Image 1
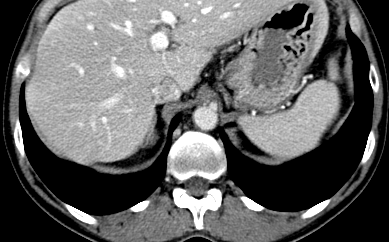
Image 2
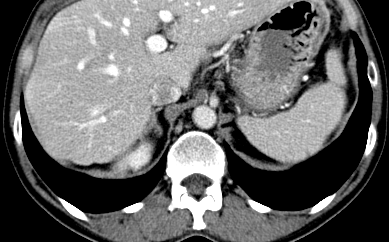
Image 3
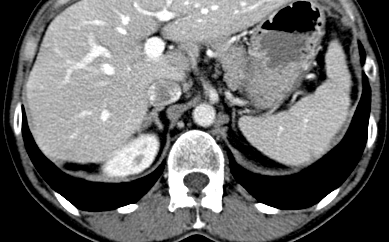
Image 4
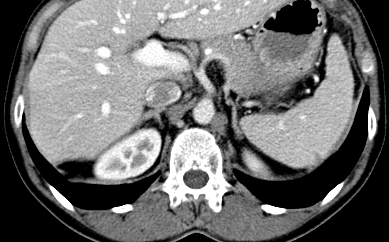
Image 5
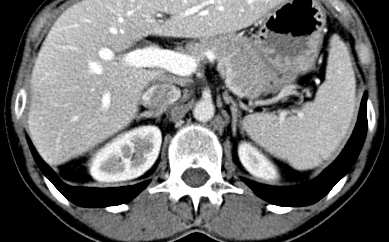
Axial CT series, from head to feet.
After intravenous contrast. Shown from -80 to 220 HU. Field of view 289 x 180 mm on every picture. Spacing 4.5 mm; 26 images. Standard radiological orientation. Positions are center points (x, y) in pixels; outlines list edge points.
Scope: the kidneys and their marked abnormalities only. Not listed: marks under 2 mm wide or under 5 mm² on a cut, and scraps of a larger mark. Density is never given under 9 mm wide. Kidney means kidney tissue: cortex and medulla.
Right kidney: first seen on image 2. The left kidney comes into view on image 4. On image 2, right kidney center (131, 157). No focal abnormality is marked on images 1 to 5.
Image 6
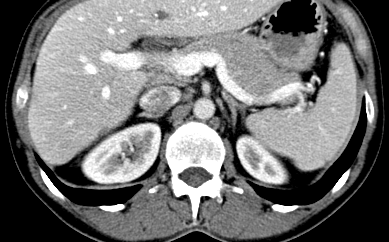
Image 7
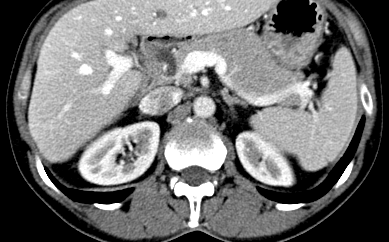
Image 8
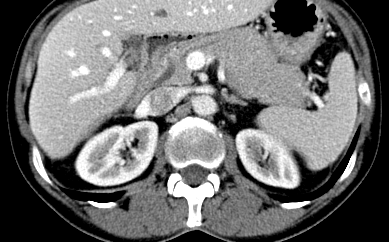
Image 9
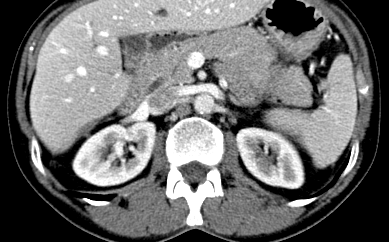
On image 7, right kidney center (119, 153) and left kidney center (265, 159). No focal abnormality is marked on images 6 to 9.
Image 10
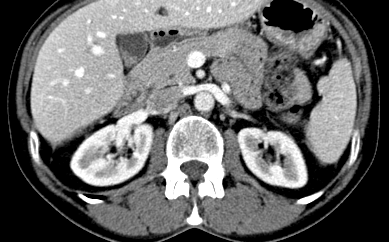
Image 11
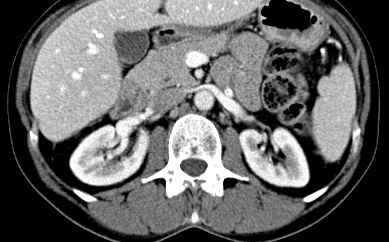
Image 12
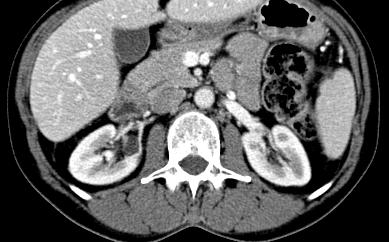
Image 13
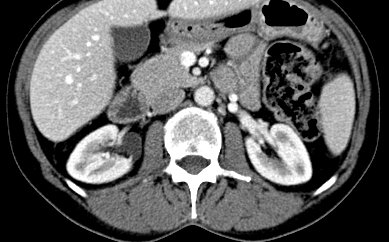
Image 12: right kidney center (103, 155) and left kidney center (277, 155). No focal abnormality is marked on images 10 to 13.
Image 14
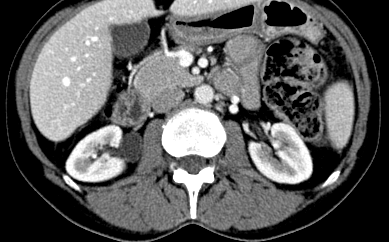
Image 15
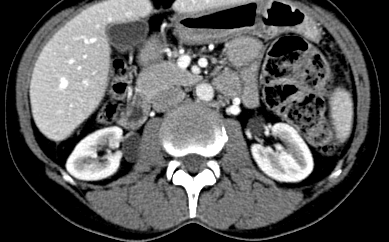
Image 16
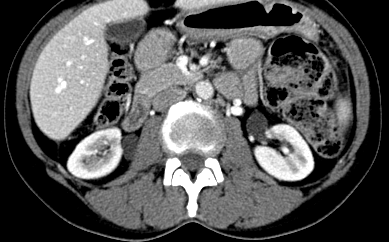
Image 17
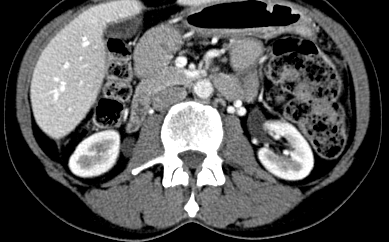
Image 17: right kidney center (94, 152) and left kidney center (286, 150). No focal abnormality is marked on images 14 to 17.
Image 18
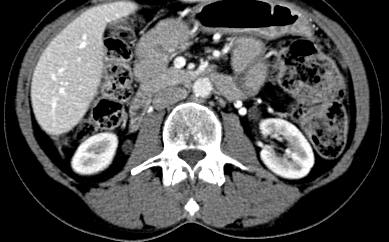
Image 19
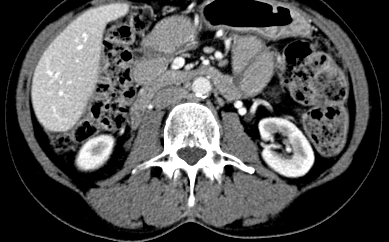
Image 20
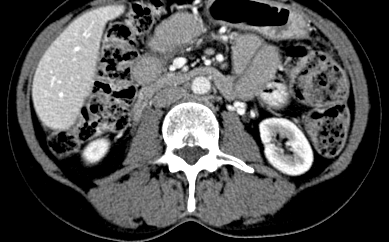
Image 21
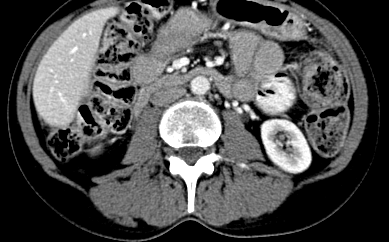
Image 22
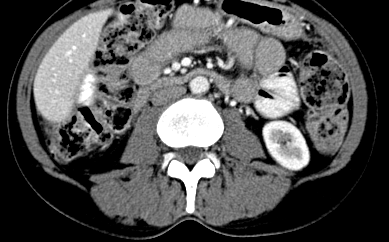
On image 18, right kidney center (94, 153) and left kidney center (287, 149). No focal abnormality is marked on images 18 to 22. The right kidney ends on image 20.
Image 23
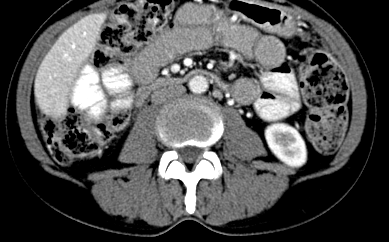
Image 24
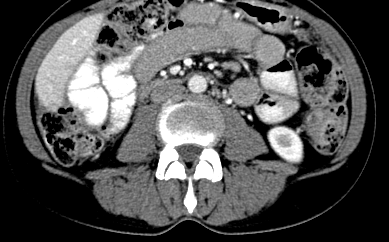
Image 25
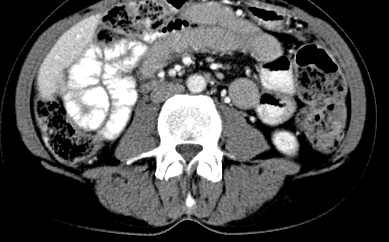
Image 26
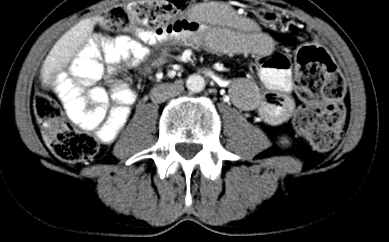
Image 25: left kidney center (285, 143). Images 23 to 26: no focal abnormality recorded. The left kidney ends on image 25.
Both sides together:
Right kidney: about 9.5 cm long, about 110 mL of kidney tissue, no marked focal abnormalities.
Left kidney: about 10.5 cm long, about 100 mL of kidney tissue, no marked focal abnormalities.